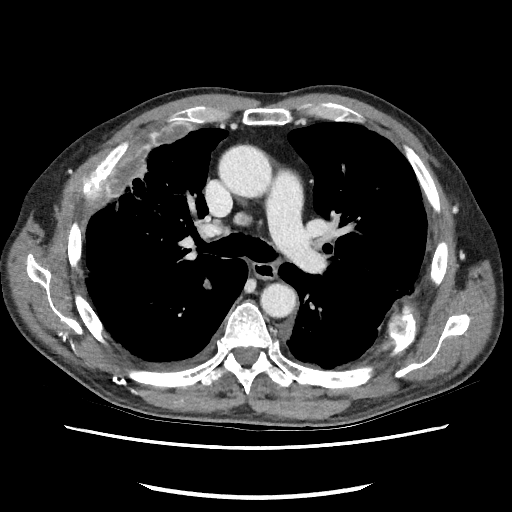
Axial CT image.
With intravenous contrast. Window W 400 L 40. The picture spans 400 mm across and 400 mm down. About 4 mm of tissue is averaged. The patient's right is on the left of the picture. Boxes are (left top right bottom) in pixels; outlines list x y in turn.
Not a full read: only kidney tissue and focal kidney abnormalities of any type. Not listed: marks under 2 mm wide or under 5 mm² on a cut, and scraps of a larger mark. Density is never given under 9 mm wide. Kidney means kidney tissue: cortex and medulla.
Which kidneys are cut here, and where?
This slice is roughly 14 cm above the level of the kidneys and shows no kidney.
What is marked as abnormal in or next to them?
None.